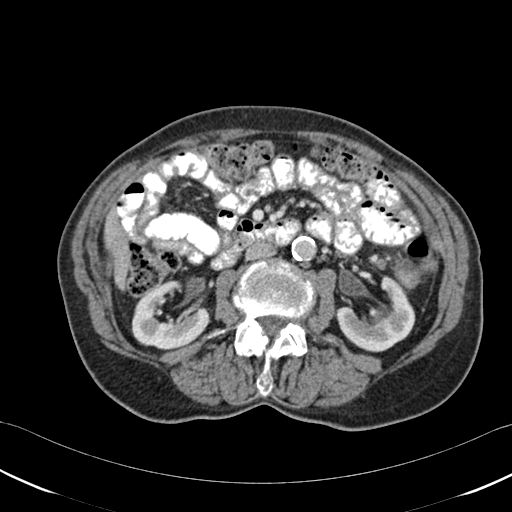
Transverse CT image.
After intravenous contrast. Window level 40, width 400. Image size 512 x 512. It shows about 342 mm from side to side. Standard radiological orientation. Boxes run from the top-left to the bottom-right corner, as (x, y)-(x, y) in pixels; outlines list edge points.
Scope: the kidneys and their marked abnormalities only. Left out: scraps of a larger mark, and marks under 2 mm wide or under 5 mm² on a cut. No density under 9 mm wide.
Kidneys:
Right kidney tissue: outline (165, 284) (169, 284) (170, 286) (173, 286) (174, 284) (177, 284) (178, 287) (167, 292) (162, 304) (157, 306) (156, 311) (154, 312) (154, 318) (158, 322) (176, 323) (180, 319) (185, 319) (187, 316) (192, 316) (198, 310) (205, 310) (208, 314) (207, 326) (205, 327) (204, 331) (199, 335) (199, 337) (191, 341) (190, 343) (185, 344) (184, 346) (176, 347) (175, 349) (157, 349) (156, 347) (139, 343) (136, 340) (135, 335) (132, 331) (132, 321) (133, 317) (135, 316) (136, 307) (138, 306) (141, 299) (144, 297) (145, 293) (155, 289) (156, 287) (164, 286). Left kidney tissue: outline (383, 278) (389, 278) (390, 280) (395, 281) (406, 293) (407, 298) (409, 299) (410, 304) (412, 305) (415, 313) (415, 322) (413, 324) (412, 329) (410, 330) (409, 335) (406, 338) (398, 341) (394, 346) (390, 347) (389, 349) (381, 350) (380, 352) (371, 352) (370, 350) (365, 350) (361, 347) (356, 346) (343, 334) (340, 328) (340, 324) (338, 323) (337, 313) (340, 308) (347, 307) (352, 308) (353, 312) (360, 320) (367, 320) (368, 322) (375, 322) (377, 320) (375, 317) (371, 316) (371, 310) (382, 310) (381, 316) (385, 319) (389, 317) (390, 315) (386, 308) (391, 306) (391, 300) (389, 299) (388, 293) (384, 289) (382, 289), at the level of its interpolar region.
[{"finding": "focal lesion", "kidney": "left", "notes": "seen only at its margin on this cut", "location": "(380, 309)-(391, 320)"}]
No focal lesion is recorded in the right kidney on this cut.